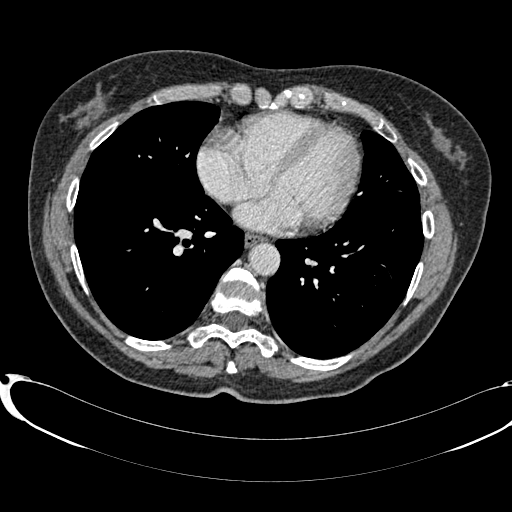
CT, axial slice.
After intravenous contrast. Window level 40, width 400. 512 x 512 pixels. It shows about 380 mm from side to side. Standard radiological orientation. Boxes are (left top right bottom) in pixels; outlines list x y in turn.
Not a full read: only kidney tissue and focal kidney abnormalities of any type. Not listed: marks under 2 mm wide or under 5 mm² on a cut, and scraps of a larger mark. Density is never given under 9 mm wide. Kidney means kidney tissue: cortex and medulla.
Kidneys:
The slice lies above the level of the kidneys, by about 11 cm; no kidney tissue is cut.